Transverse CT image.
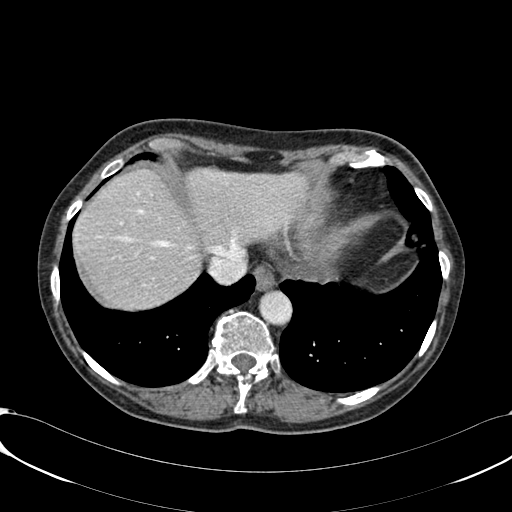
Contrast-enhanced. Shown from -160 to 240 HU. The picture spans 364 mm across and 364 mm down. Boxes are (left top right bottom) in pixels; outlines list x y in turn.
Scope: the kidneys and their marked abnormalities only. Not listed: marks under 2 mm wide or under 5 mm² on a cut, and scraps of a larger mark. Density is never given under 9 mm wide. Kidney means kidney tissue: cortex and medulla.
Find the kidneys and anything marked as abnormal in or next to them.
This slice is about 6 cm above the level of the kidneys and shows no kidney.